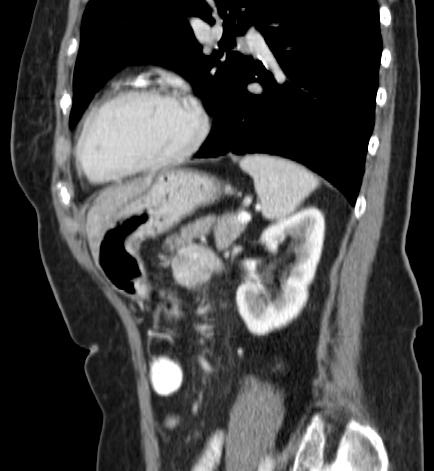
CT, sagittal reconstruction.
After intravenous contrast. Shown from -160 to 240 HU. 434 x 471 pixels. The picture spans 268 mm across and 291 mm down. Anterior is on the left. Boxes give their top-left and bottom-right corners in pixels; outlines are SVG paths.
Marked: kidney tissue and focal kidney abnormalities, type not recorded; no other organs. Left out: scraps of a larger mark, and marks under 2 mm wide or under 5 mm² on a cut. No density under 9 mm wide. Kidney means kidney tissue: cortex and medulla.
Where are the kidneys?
Left kidney tissue: x1=235 y1=205 x2=327 y2=337.
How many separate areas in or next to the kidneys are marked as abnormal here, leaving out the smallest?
None.
The left kidney shows no marked focal abnormality here.